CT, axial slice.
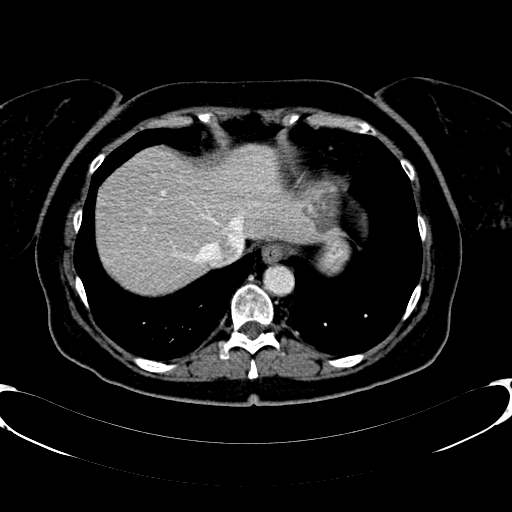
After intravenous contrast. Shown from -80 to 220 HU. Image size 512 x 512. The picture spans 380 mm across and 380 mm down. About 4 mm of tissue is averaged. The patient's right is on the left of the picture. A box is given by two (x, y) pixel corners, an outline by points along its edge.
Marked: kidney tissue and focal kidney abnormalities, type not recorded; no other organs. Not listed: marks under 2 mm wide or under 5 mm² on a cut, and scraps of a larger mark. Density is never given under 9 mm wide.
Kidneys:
No kidney is on this slice, which lies about 6 cm above the level of the kidney.